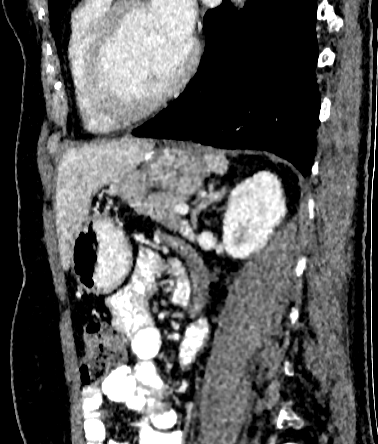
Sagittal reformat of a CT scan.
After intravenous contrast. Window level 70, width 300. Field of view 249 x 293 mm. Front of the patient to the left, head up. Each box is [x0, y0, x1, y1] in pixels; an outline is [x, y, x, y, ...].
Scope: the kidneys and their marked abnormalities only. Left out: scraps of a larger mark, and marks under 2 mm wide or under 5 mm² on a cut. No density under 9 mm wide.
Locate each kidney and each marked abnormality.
Left kidney tissue: [222, 170, 286, 259].
The left kidney shows no marked lesion here.